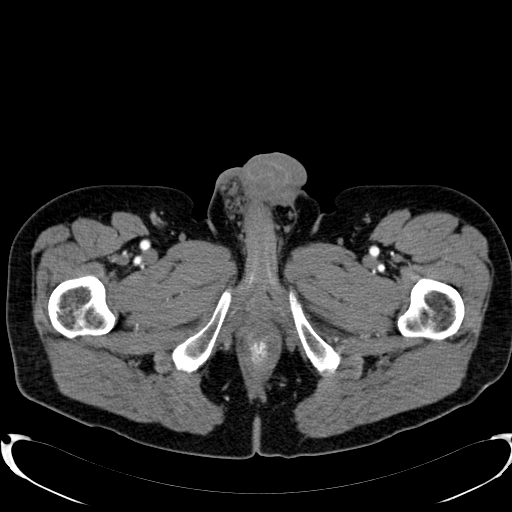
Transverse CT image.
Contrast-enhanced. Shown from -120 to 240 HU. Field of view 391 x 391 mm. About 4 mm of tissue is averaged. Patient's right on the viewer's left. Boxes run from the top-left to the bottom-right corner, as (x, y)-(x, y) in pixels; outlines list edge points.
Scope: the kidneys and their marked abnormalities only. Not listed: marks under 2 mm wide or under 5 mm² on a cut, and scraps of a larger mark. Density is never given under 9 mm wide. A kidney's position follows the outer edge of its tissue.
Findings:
The slice lies below the level of the kidney, by about 23 cm; no kidney tissue is cut.